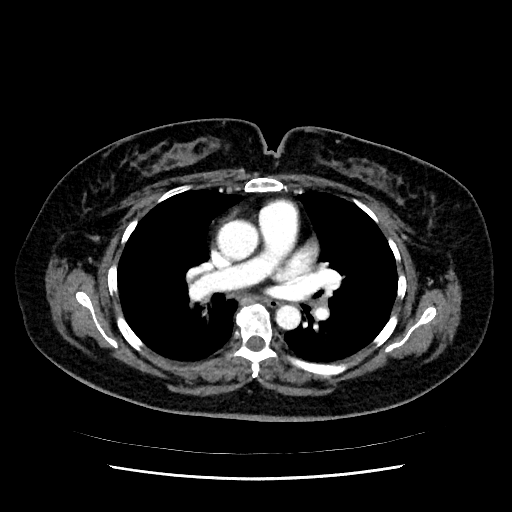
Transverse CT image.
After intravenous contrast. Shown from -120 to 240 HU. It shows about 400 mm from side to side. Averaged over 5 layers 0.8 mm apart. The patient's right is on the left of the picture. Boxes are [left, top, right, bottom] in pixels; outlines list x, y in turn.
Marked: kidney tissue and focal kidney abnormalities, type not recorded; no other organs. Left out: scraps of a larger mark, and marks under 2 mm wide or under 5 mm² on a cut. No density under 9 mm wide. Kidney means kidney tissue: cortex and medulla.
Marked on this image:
This slice is roughly 13 cm above the level of the kidneys and shows no kidney.